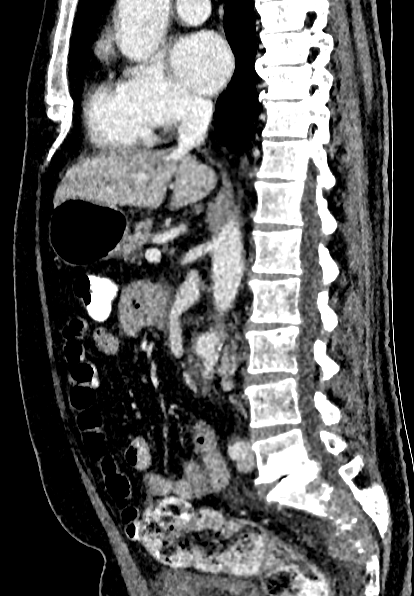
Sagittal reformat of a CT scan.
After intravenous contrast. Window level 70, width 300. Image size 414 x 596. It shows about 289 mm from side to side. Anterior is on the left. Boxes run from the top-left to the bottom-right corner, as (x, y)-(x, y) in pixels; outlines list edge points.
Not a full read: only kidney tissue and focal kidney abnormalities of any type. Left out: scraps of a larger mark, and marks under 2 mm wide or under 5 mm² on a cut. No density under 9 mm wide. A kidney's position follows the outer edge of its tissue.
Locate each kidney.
No left kidney tissue is outlined on this cut, only the abnormality.
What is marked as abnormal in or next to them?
- Abnormality of the left kidney, at (176, 316)-(190, 328); only its edge is cut here.